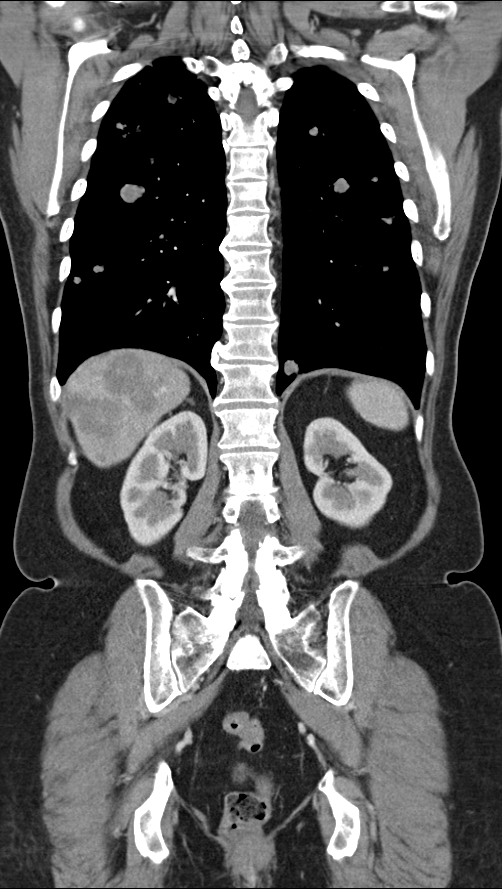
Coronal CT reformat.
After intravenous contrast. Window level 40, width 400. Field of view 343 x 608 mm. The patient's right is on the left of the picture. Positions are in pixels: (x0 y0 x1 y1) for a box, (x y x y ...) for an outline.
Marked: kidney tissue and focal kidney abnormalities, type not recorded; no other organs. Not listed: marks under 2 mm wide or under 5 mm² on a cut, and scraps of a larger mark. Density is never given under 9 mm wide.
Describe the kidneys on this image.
Right kidney (118 409 210 547). The left renal parenchyma is at (302 415 394 527).
No focal abnormality is marked in either kidney on this image.